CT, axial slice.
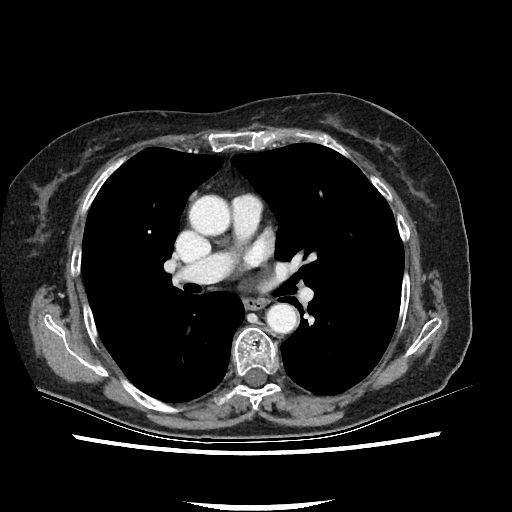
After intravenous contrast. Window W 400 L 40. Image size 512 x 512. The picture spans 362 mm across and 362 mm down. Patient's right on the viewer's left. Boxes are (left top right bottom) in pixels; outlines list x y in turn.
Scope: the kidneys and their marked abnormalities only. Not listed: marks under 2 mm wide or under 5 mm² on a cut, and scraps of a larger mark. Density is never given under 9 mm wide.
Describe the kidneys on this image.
The slice lies above the level of the kidneys, by about 15 cm; no kidney tissue is cut.